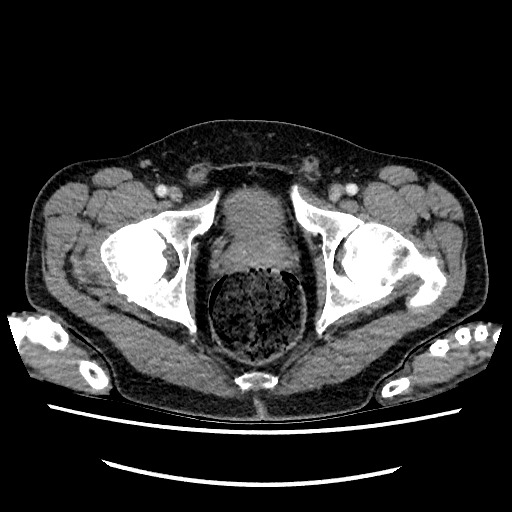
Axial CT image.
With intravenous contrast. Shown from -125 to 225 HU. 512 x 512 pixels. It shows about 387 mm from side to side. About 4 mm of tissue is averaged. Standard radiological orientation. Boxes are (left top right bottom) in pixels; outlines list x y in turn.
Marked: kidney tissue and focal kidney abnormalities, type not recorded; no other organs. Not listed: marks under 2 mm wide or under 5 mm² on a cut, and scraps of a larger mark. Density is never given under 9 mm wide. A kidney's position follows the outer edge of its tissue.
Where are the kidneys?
The slice lies below the level of the kidney, by roughly 18 cm; no kidney tissue is cut.
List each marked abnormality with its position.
None.